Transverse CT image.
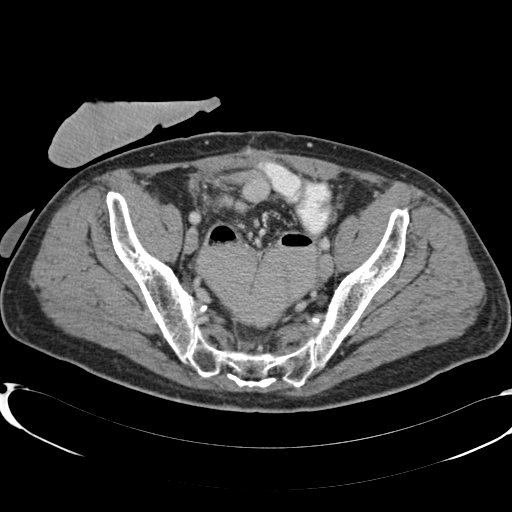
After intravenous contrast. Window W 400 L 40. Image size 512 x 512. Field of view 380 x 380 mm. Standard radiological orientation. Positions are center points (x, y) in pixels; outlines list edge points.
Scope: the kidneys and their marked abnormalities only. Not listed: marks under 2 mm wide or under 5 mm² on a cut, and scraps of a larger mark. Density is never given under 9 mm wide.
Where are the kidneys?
The slice lies below the level of the kidney, by roughly 9 cm; no kidney tissue is cut.
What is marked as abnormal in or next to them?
None.